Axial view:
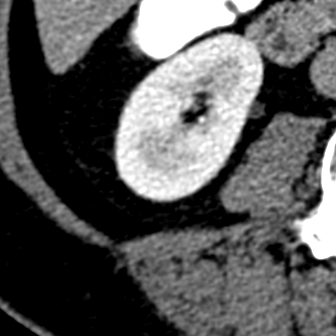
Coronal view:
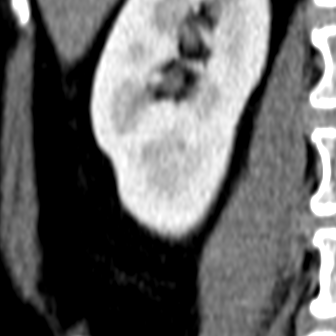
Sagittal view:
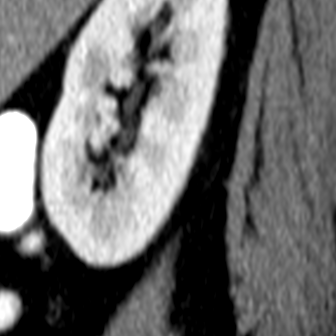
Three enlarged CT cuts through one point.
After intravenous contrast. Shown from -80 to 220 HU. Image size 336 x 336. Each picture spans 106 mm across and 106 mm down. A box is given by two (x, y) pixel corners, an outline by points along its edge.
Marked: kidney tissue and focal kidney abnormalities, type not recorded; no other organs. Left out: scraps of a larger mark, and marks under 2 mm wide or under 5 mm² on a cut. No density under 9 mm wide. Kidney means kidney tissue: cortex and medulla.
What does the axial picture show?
Right kidney tissue: (110, 29)-(266, 207).
No focal abnormality is marked in the right kidney on this image.
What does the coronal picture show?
The right renal parenchyma is at (87, 0)-(275, 241) (partly outside the picture).
The right kidney shows no marked focal abnormality here.
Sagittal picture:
Right kidney (37, 0)-(232, 271) (partly outside the picture).
No focal abnormality is recorded in the right kidney on this cut.